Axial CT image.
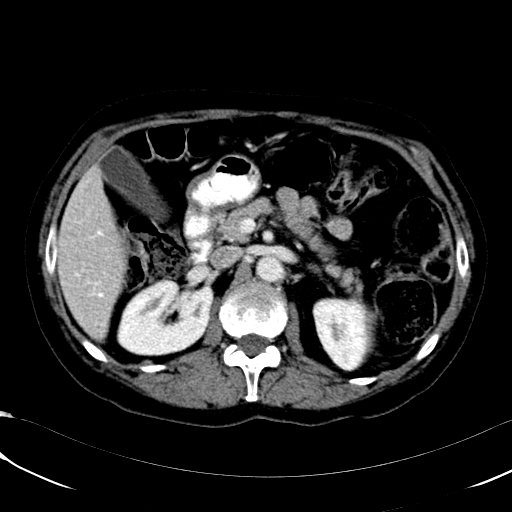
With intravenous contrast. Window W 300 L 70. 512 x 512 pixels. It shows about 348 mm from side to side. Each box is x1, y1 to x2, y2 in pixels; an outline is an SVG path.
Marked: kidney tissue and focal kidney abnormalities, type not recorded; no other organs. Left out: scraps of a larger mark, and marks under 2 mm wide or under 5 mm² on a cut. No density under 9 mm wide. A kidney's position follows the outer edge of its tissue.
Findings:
Right kidney tissue: x1=115 y1=279 x2=215 y2=357. Left kidney x1=311 y1=297 x2=374 y2=373; the slice crosses its upper pole.
No focal abnormality is marked in either kidney on this image.